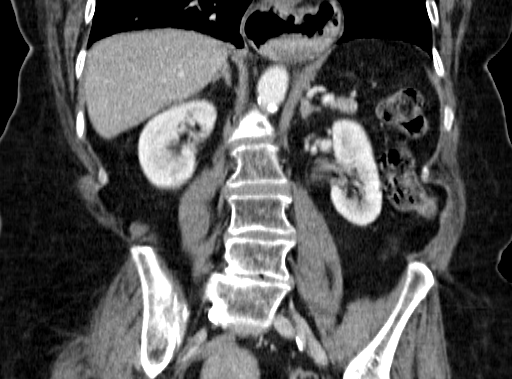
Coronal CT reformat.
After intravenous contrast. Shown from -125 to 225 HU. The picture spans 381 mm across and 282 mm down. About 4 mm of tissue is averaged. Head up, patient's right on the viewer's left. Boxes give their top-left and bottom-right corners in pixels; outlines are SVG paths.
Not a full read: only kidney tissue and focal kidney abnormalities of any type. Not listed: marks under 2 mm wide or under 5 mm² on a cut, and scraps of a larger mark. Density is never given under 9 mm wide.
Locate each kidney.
Right kidney tissue: outline M198 100H203L209 103L215 111L216 118L211 132L202 138V129L196 123H182L178 126V128L181 130L178 143L173 148V150L178 153L184 145L194 144V171L191 177L184 184L176 188H163L153 184L146 176L139 160L138 146L142 132L147 123L162 112L172 107L180 106L185 103Z. Left kidney tissue: outline M340 120H349L354 123H357L363 129L370 142L372 154L379 174L380 188L382 192V207L379 216L367 226H356L349 222L346 218H344L333 205L331 197L332 184L336 183L351 198H356L358 201H359L363 196L361 183L356 173L353 170L344 169L336 159L332 137V128L334 124Z.
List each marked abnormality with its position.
No focal abnormality is recorded in either kidney on this cut.